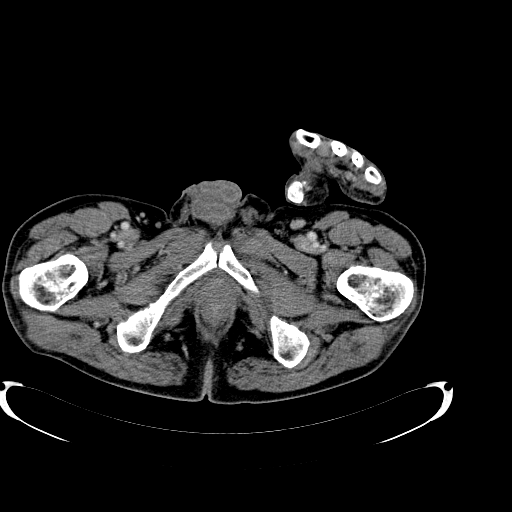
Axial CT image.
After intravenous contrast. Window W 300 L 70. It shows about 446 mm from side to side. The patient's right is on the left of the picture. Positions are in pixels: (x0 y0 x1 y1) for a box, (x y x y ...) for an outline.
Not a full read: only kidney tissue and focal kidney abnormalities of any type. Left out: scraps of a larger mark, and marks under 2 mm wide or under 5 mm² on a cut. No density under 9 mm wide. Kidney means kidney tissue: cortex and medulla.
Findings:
The slice lies below the level of the kidneys, by about 21 cm; no kidney tissue is cut.